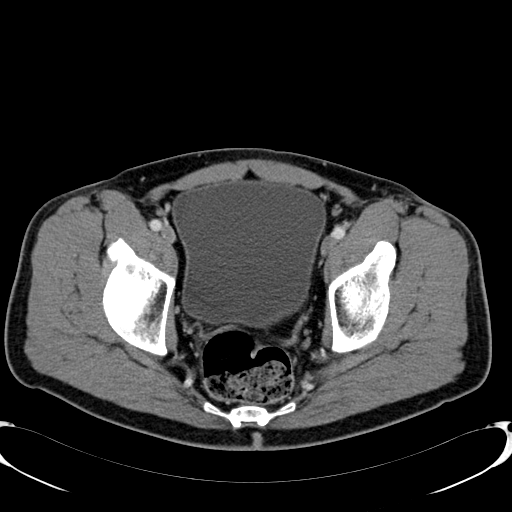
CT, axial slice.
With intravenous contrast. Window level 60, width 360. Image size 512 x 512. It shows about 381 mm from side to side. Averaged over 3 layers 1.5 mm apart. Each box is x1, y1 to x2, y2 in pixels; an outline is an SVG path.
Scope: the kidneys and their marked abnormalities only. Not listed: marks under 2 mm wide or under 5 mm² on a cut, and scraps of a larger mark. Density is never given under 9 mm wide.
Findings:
This slice is roughly 17 cm below the level of the kidneys and shows no kidney.